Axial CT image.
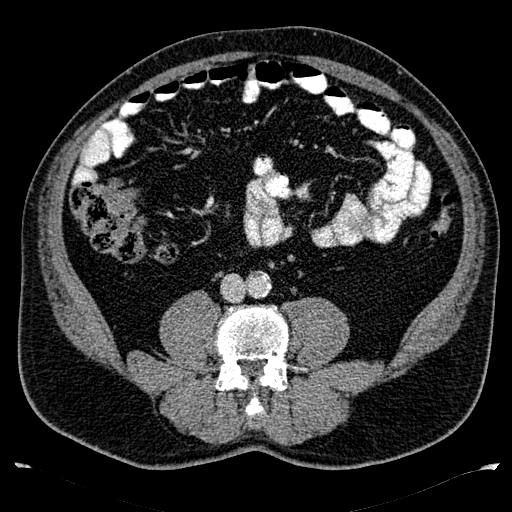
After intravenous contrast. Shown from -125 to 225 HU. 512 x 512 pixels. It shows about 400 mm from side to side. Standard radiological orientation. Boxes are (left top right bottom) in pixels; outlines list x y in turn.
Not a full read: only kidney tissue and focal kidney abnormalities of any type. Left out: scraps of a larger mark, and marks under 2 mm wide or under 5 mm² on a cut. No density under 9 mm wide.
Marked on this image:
No kidney is on this slice, which lies less than 3 cm below the level of the kidneys.